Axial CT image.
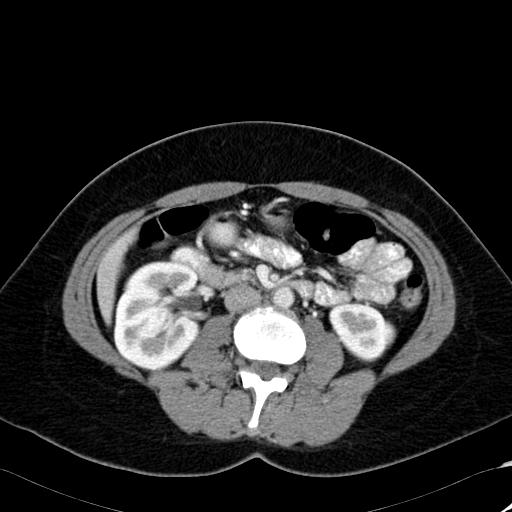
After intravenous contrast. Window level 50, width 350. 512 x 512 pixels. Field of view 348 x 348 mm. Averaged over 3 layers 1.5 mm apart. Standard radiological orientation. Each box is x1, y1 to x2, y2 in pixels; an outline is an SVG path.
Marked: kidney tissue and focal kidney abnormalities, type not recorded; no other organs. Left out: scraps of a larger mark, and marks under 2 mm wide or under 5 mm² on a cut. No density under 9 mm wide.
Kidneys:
The right renal parenchyma is at x1=112 y1=261 x2=201 y2=371, at the level of its interpolar region. The left renal parenchyma is at x1=328 y1=303 x2=397 y2=362, cut through its lower pole.
No lesion is recorded in either kidney on this cut.